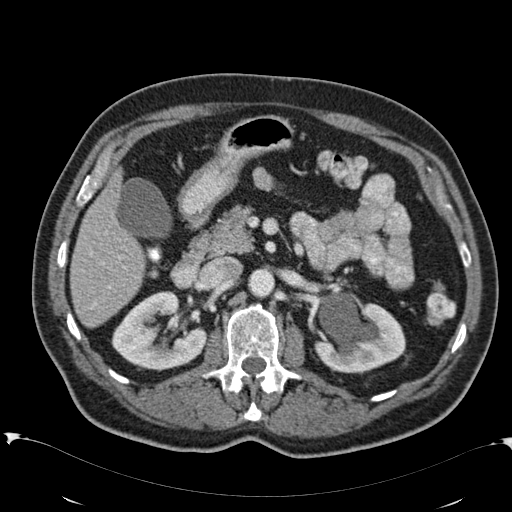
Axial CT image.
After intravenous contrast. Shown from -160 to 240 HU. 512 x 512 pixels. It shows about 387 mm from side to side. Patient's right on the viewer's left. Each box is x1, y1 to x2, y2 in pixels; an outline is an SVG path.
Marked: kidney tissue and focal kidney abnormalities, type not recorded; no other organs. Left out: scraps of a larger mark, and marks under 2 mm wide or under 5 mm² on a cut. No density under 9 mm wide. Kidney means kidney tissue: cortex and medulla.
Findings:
Right kidney tissue: x1=110 y1=290 x2=208 y2=372, at the level of its interpolar region. Left kidney x1=313 y1=302 x2=407 y2=374, cut through its interpolar region.
No focal abnormality is marked in either kidney on this image.